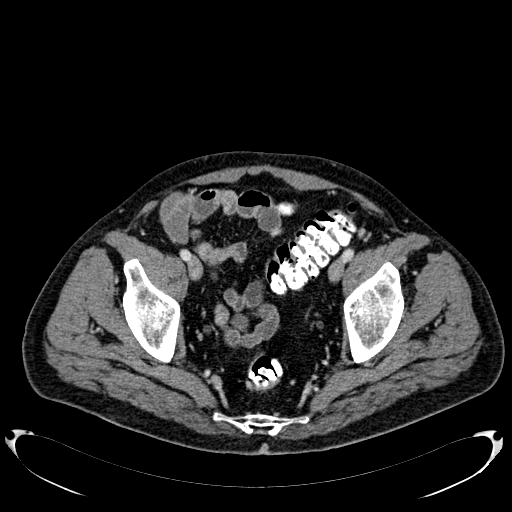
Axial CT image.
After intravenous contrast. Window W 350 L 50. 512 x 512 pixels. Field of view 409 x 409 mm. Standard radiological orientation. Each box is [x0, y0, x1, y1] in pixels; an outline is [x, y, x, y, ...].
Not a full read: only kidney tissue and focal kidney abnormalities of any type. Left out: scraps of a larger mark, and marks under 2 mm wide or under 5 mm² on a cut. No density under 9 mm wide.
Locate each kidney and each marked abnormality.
This slice is roughly 14 cm below the level of the kidneys and shows no kidney.